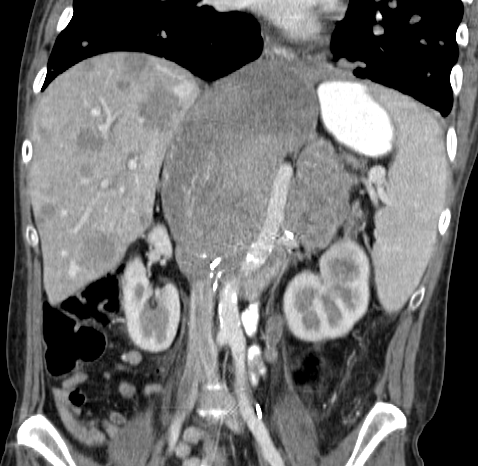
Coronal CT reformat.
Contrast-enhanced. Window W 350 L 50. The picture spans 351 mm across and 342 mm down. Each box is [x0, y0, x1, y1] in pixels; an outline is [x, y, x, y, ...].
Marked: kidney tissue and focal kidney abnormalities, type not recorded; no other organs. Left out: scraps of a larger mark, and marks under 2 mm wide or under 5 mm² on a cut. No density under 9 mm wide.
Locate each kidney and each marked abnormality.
Right kidney tissue: in two parts, outline [136, 261, 140, 261, 146, 270, 145, 274, 148, 279, 149, 286, 159, 289, 171, 284, 175, 286, 179, 293, 179, 325, 174, 336, 174, 340, 167, 349, 162, 351, 149, 351, 139, 347, 130, 334, 129, 323, 124, 307, 124, 291, 128, 282, 127, 278, 124, 273, 127, 270, 128, 265] and outline [157, 227, 163, 227, 167, 233, 171, 247, 171, 253, 169, 257, 164, 256, 162, 253, 158, 251, 148, 240, 151, 234, 150, 232]. Left kidney tissue: outline [338, 243, 355, 243, 363, 248, 366, 252, 369, 275, 368, 302, 366, 305, 367, 308, 364, 314, 357, 320, 354, 326, 345, 333, 320, 340, 301, 339, 289, 328, 289, 324, 285, 316, 286, 311, 284, 308, 284, 300, 289, 283, 294, 279, 295, 276, 302, 274, 304, 272, 312, 272, 317, 276, 320, 276, 320, 261, 323, 255].
No focal lesion is recorded in either kidney on this cut.